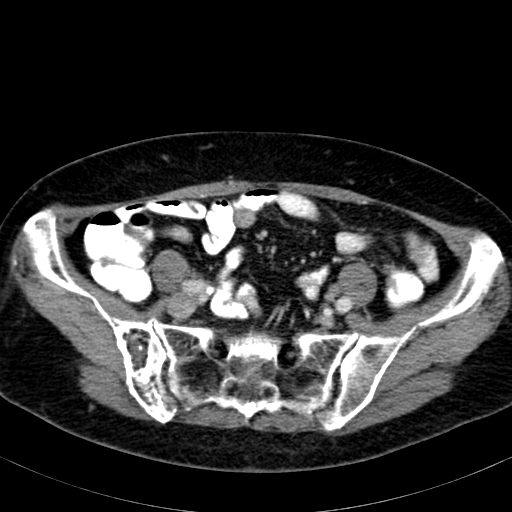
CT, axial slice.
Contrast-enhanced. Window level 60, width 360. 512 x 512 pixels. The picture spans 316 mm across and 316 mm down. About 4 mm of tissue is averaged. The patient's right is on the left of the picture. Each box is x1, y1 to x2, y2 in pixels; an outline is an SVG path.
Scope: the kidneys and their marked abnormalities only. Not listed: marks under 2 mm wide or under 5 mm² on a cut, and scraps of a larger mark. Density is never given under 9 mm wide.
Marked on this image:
No kidney is on this slice, which lies about 9 cm below the level of the kidneys.